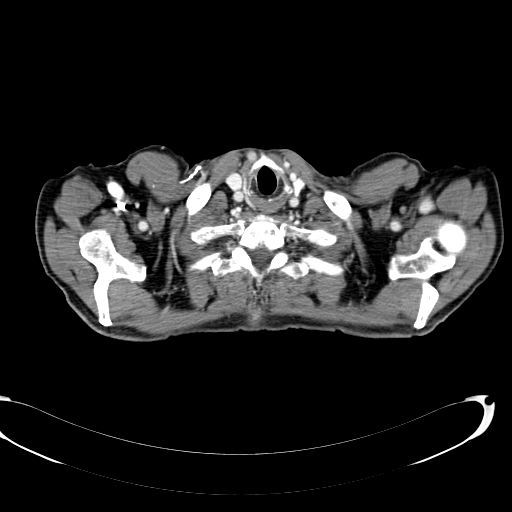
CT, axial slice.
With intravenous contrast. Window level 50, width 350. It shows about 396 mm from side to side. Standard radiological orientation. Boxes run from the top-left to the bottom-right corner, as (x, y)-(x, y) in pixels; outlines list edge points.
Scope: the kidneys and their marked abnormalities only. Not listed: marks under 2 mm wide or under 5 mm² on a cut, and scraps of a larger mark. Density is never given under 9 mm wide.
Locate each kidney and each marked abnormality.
This slice is about 27 cm above the level of the kidney and shows no kidney.